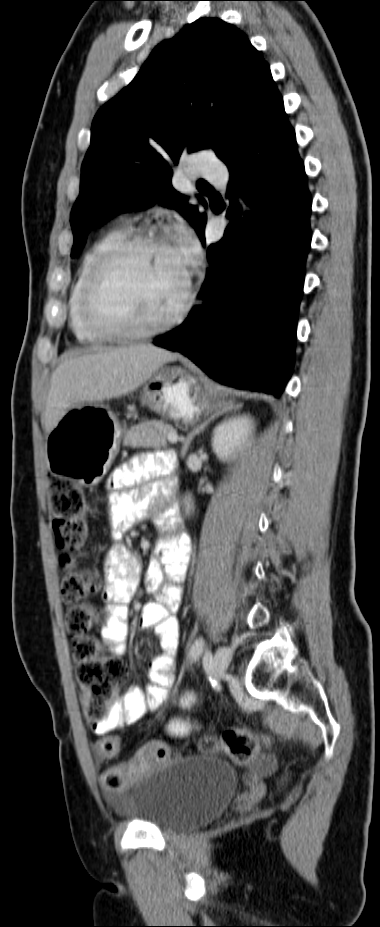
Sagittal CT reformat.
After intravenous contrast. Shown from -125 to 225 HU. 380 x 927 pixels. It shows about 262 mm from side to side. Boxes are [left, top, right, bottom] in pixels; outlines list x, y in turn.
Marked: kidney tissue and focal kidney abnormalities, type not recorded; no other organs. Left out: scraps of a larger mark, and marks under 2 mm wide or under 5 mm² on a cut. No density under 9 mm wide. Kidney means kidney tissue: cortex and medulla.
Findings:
Left kidney tissue: outline [234, 418, 249, 419, 254, 423, 253, 430, 248, 438, 240, 445, 238, 450, 228, 459, 223, 460, 214, 452, 212, 446, 213, 433, 222, 422, 229, 421].
The left kidney shows no marked abnormality here.